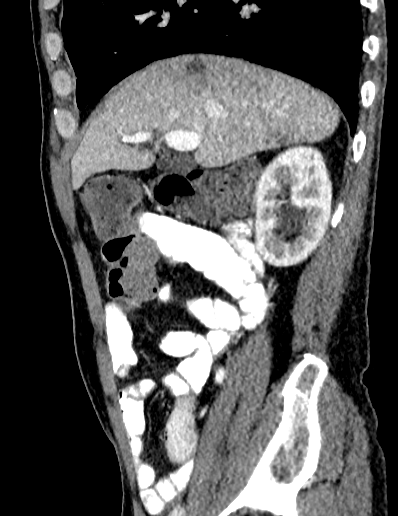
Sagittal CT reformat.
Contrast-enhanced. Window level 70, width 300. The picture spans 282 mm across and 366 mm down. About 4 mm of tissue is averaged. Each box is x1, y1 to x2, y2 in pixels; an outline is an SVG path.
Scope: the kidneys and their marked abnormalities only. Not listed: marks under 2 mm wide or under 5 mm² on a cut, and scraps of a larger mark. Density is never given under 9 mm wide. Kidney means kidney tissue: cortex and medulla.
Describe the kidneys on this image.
The right renal parenchyma is at x1=253 y1=144 x2=334 y2=269.
| Finding | Site and notes | Size | Density | Location |
|---|---|---|---|---|
| focal lesion, right kidney | - | 31 by 28 mm | mean about 15 HU, hypodense to the adjacent parenchyma (115 HU) | x1=272 y1=197 x2=314 y2=242 |